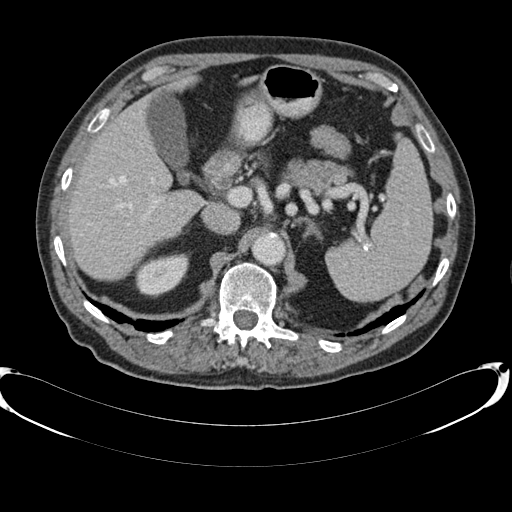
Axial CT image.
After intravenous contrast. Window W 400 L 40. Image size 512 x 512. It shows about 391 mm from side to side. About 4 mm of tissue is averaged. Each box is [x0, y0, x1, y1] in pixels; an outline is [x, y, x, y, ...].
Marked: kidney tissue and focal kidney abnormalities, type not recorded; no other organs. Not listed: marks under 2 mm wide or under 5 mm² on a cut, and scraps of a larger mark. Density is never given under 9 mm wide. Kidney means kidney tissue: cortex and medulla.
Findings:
The right renal parenchyma is at [134, 252, 191, 297]; the slice crosses its upper third. No left kidney on this image.
No focal abnormality is recorded in the right kidney on this cut.